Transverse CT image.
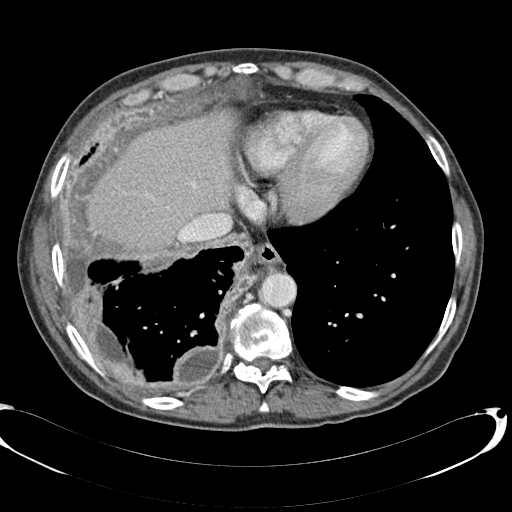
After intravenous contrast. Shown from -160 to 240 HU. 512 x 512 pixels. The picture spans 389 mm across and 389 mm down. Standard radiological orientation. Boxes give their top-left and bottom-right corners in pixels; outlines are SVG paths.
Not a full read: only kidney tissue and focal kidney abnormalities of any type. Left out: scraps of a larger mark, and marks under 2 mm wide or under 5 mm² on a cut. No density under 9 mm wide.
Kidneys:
No kidney is on this slice, which lies about 6 cm above the level of the kidney.